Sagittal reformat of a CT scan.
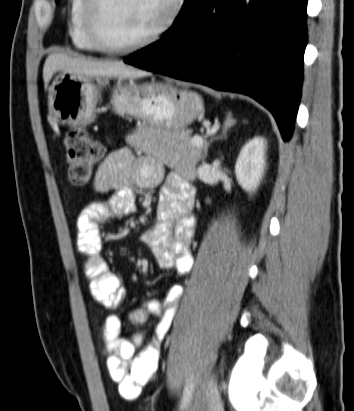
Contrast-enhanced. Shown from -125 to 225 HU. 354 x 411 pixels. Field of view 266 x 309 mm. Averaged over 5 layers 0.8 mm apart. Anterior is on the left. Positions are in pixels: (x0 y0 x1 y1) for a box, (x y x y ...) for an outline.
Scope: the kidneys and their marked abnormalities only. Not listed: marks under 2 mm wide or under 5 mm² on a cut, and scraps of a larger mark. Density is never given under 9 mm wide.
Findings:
Left kidney (233 135 268 194).
No focal abnormality is recorded in the left kidney on this cut.